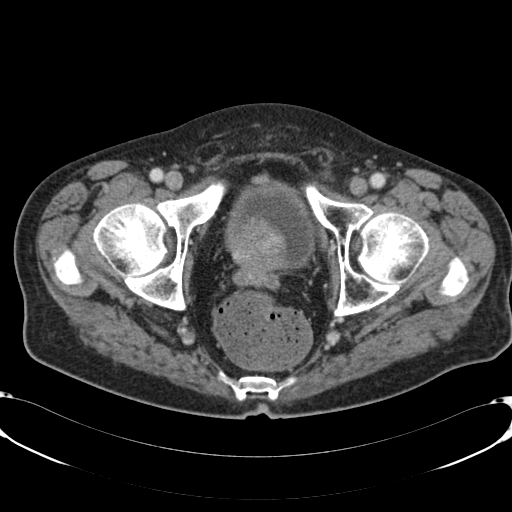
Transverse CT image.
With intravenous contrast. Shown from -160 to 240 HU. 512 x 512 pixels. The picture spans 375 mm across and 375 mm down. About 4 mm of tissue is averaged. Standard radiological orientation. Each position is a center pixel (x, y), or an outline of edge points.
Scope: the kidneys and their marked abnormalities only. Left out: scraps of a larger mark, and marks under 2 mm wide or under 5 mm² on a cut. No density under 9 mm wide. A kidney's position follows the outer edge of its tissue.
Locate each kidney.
No kidney is on this slice, which lies about 17 cm below the level of the kidneys.
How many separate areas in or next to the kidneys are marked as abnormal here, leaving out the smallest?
None.